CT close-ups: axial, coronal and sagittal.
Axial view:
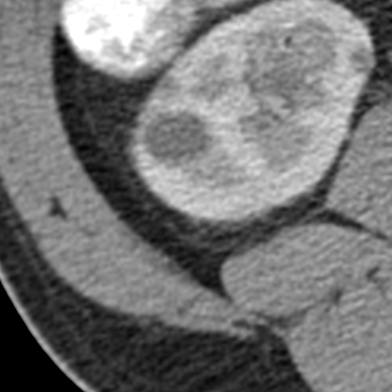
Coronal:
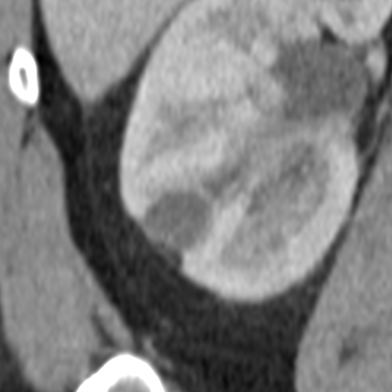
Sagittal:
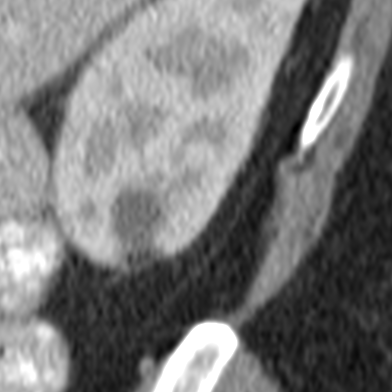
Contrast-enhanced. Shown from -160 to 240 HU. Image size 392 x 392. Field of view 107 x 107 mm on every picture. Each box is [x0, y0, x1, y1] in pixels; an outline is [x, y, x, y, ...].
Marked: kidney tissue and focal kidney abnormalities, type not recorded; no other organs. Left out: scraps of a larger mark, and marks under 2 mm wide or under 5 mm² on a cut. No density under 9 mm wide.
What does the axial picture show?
The right renal parenchyma is at [126, 0, 375, 227], cut through its lower pole.
17 mm focal abnormality of the right kidney, lateral part, at [145, 110, 210, 165]; mean about 25 HU, lower than the kidney tissue beside it (about 110 HU).
Focal abnormality of the right kidney, medial part, 8 mm, at [350, 44, 382, 73].
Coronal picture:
Right kidney tissue: outline [193, 0, 391, 0, 389, 20, 381, 29, 373, 44, 361, 50, 349, 48, 340, 36, 330, 31, 325, 23, 291, 22, 285, 25, 278, 60, 282, 98, 279, 105, 279, 123, 277, 124, 286, 131, 292, 131, 316, 126, 330, 117, 335, 117, 351, 125, 352, 169, 349, 207, 322, 259, 300, 285, 279, 297, 258, 303, 235, 302, 219, 298, 210, 289, 200, 287, 182, 268, 181, 255, 197, 241, 205, 224, 206, 210, 199, 199, 184, 194, 170, 194, 151, 209, 147, 230, 143, 230, 131, 216, 124, 201, 122, 168, 124, 138, 129, 112, 137, 97, 148, 63, 169, 24] (cut off by the picture's edge).
Focal abnormality of the right kidney, lateral lower pole, 17 mm, at [146, 191, 208, 256].
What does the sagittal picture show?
Right kidney tissue: outline [159, 0, 304, 0, 304, 3, 297, 15, 293, 36, 284, 49, 271, 92, 262, 108, 255, 136, 227, 189, 217, 202, 216, 209, 202, 230, 189, 243, 169, 255, 142, 255, 142, 250, 151, 248, 156, 240, 162, 224, 162, 213, 151, 193, 125, 194, 113, 206, 112, 218, 119, 240, 127, 244, 131, 252, 118, 261, 98, 261, 91, 255, 81, 253, 71, 242, 62, 225, 55, 219, 52, 204, 52, 183, 58, 134, 67, 118, 67, 102, 72, 88, 99, 47, 123, 23, 131, 21, 138, 12] (partly outside the picture).
- 17 mm focal abnormality of the right kidney, lower pole, at [110, 190, 164, 256].
The focal abnormality at [145, 110, 210, 165] (axial), [146, 191, 208, 256] (coronal) and [110, 190, 164, 256] (sagittal) is one and the same: right kidney, lateral lower pole, 17 mm wide, 14 mm deep and 17 mm tall on these cuts.